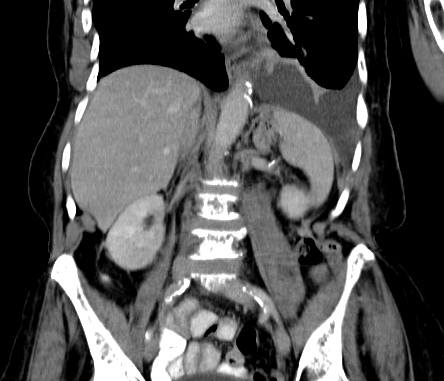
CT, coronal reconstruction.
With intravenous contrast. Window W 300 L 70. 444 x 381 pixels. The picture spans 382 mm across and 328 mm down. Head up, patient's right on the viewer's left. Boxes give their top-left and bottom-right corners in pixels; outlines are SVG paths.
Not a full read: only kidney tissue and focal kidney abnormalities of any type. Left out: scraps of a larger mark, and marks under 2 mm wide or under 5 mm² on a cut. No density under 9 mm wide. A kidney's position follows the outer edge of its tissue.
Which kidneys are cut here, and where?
The right renal parenchyma is at x1=104 y1=193 x2=166 y2=272. The left renal parenchyma is at x1=276 y1=184 x2=312 y2=221.
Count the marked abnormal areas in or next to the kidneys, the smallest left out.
None.
No focal abnormality is marked in either kidney on this image.